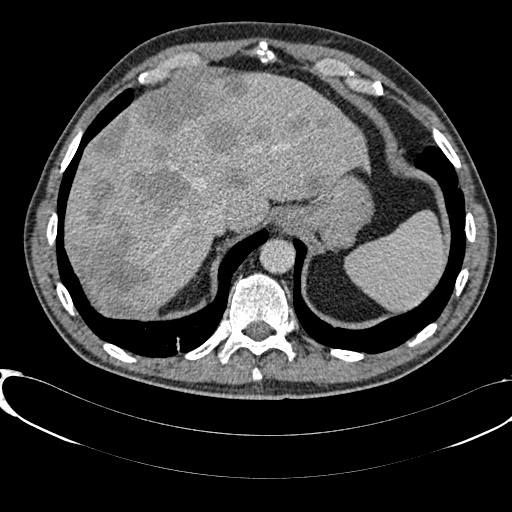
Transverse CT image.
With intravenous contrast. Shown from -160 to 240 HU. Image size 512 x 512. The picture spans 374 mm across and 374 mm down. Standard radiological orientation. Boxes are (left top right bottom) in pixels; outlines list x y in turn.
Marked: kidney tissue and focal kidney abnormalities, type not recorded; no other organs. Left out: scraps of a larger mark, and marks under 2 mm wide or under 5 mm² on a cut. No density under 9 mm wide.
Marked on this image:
This slice is roughly 3 cm above the level of the kidneys and shows no kidney.